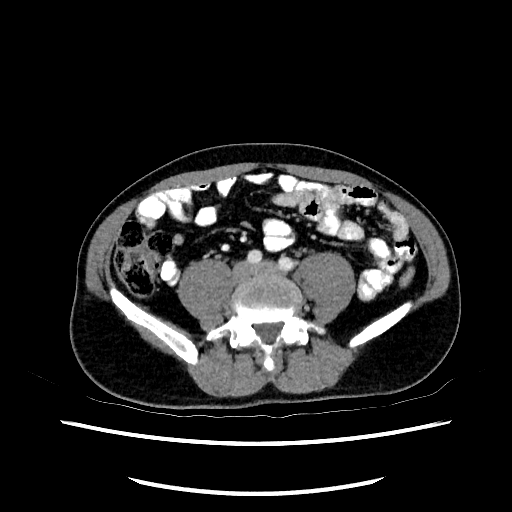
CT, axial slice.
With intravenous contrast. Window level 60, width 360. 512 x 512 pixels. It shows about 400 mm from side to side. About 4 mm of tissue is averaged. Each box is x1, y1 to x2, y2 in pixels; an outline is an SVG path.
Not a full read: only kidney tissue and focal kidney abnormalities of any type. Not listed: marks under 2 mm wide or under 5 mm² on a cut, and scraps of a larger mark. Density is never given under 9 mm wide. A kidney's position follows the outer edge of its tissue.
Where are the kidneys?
The slice lies below the level of the kidneys, by roughly 4 cm; no kidney tissue is cut.
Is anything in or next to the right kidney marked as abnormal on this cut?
No.
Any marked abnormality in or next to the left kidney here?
No.